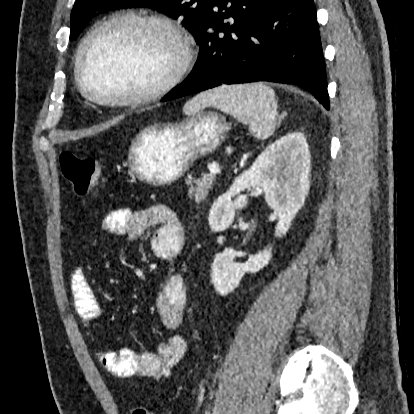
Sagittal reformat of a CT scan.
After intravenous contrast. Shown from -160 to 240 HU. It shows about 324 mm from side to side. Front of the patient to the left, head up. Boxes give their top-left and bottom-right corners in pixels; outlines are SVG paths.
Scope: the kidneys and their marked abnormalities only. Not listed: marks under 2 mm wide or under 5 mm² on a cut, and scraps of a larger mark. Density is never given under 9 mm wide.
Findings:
Left kidney tissue: in two parts, outline M293 133L303 134L309 146L310 177L309 186L307 188V194L303 204L295 217L289 223L286 231L282 234H276L279 217L276 211L268 204L266 195L261 190V187L259 185H251L232 195L230 197V199L232 206L234 208L233 218L230 224L226 227L220 229L215 228L210 223L209 213L218 199L231 191L233 185L239 177L243 173H246L252 168L254 163L258 160L261 154L268 147L283 137Z and outline M263 251H267L269 253L268 262L266 264L257 270H248L234 284L230 291H219L215 280L212 277V267L219 254H228V259L230 261L236 263H245L250 258L251 255H255Z.
No lesion is recorded in the left kidney on this cut.